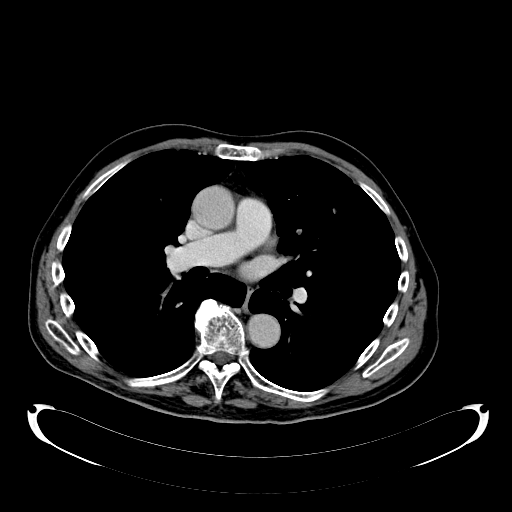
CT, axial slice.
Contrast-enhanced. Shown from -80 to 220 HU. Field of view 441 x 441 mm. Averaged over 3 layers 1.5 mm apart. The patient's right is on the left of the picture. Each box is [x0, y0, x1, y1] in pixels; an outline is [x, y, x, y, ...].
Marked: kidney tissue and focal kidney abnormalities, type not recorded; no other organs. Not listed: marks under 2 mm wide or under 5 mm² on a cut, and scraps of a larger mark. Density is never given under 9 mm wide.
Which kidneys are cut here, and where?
This slice is about 13 cm above the level of the kidneys and shows no kidney.
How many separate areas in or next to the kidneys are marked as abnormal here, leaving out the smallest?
None.